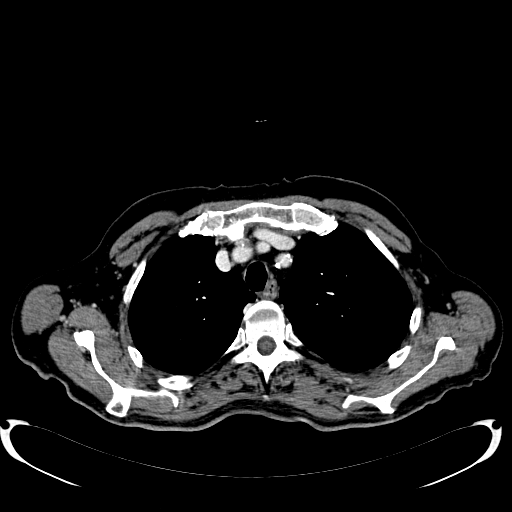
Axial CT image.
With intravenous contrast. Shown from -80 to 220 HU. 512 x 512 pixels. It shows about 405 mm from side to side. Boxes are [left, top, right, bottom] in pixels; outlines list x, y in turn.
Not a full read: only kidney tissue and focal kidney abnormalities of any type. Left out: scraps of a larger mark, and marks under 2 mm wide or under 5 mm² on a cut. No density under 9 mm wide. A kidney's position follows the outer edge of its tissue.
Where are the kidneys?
This slice is about 24 cm above the level of the kidney and shows no kidney.
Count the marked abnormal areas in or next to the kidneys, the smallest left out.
None.